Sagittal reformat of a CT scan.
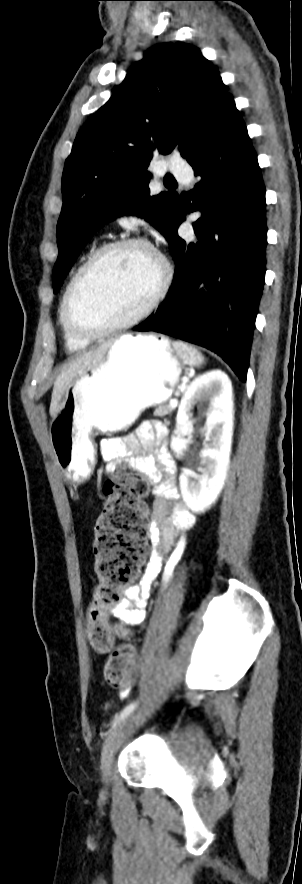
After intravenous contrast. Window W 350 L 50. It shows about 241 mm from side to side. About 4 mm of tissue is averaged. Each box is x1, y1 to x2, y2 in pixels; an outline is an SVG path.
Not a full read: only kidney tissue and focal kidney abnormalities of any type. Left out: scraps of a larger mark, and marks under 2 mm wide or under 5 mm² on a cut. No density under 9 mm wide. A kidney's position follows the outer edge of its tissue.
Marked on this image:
Left kidney tissue: x1=169 y1=368 x2=236 y2=514.
No focal abnormality is marked in the left kidney on this image.